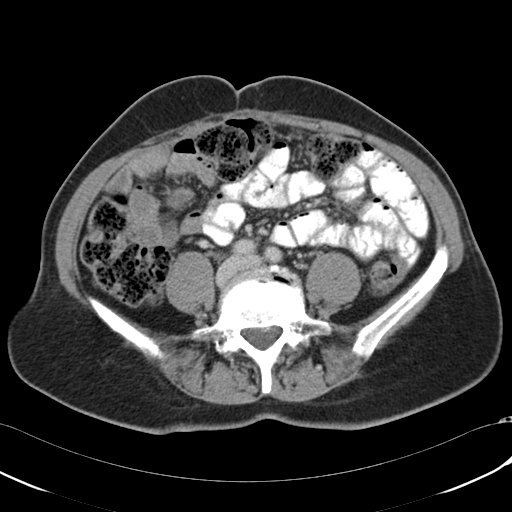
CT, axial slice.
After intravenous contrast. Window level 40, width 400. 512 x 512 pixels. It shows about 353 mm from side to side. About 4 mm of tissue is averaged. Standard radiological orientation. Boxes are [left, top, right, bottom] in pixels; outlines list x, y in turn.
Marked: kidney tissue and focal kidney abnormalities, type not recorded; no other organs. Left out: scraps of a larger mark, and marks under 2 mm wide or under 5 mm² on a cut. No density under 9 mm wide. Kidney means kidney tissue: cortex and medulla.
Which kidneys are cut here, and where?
No kidney is on this slice, which lies about 3 cm below the level of the kidneys.
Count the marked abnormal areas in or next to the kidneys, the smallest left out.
None.